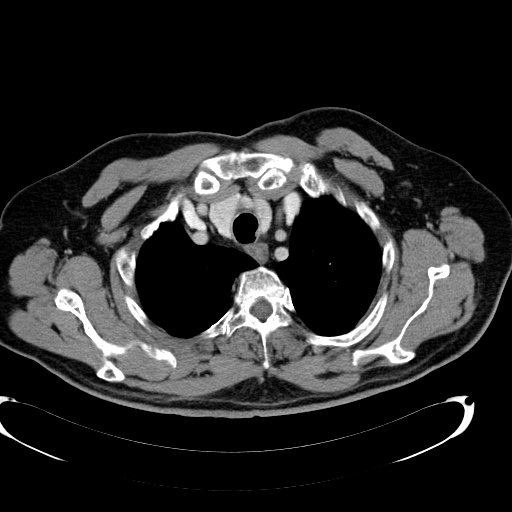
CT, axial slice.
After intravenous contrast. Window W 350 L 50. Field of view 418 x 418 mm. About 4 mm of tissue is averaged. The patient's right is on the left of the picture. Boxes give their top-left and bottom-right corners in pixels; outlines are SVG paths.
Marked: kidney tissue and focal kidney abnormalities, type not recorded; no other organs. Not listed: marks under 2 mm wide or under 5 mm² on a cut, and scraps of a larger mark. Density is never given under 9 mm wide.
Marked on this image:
No kidney is on this slice, which lies roughly 24 cm above the level of the kidneys.